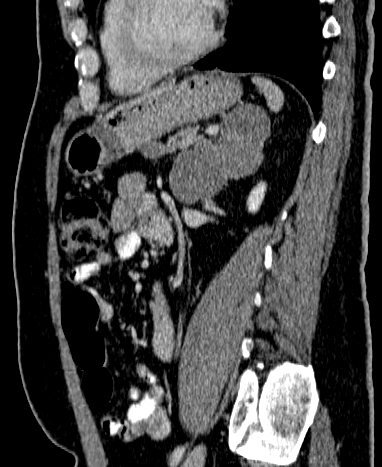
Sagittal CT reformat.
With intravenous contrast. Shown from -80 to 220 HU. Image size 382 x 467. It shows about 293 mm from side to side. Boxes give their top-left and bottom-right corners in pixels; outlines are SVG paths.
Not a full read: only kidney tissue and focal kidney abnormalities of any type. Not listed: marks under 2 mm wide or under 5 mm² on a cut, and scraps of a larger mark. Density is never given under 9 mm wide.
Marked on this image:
Left kidney tissue: x1=246 y1=182 x2=267 y2=211.
No focal abnormality is marked in the left kidney on this image.